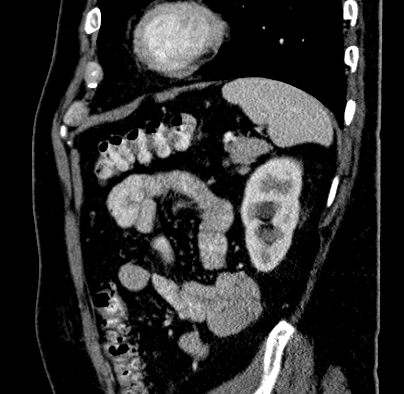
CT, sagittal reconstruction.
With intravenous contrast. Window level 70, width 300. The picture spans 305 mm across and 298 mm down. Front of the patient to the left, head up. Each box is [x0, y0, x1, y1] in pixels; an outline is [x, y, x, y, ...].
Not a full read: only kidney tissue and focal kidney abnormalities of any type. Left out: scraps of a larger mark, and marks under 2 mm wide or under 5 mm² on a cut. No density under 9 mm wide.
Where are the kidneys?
Left kidney tissue: outline [281, 157, 297, 161, 302, 168, 300, 218, 293, 234, 291, 244, 284, 259, 272, 271, 260, 272, 253, 265, 247, 248, 245, 228, 241, 217, 242, 203, 248, 182, 255, 170, 268, 160].
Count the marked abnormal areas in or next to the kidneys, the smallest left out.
None.
No focal abnormality is marked in the left kidney on this image.